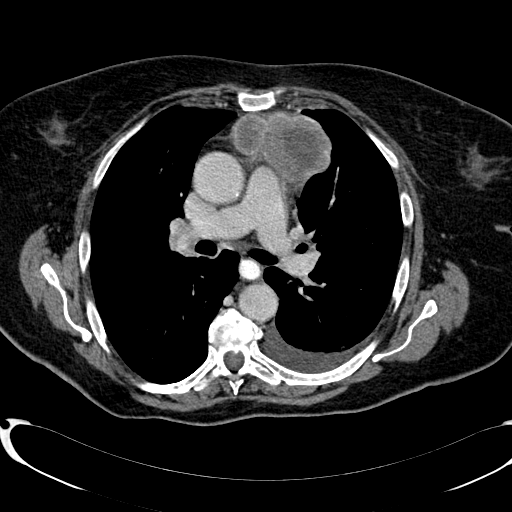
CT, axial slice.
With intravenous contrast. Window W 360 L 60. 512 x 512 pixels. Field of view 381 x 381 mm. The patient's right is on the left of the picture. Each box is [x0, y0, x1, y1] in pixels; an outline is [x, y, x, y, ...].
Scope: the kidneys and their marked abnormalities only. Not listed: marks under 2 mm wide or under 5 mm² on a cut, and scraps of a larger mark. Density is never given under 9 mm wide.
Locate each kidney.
The slice lies above the level of the kidneys, by roughly 14 cm; no kidney tissue is cut.
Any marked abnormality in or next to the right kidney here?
No.
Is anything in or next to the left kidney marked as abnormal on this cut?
No.